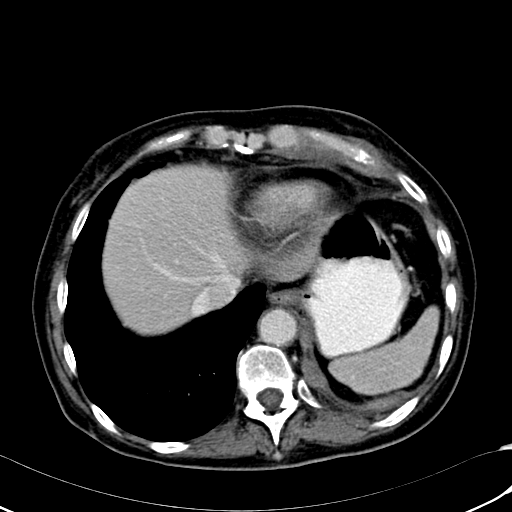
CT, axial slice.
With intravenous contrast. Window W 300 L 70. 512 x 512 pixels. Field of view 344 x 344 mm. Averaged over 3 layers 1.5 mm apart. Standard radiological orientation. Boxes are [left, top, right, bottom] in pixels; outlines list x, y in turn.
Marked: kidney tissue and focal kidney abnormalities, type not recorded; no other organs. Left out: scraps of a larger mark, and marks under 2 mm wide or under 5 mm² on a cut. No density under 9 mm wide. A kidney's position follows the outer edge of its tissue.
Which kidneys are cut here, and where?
This slice is roughly 4 cm above the level of the kidneys and shows no kidney.
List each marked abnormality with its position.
None.